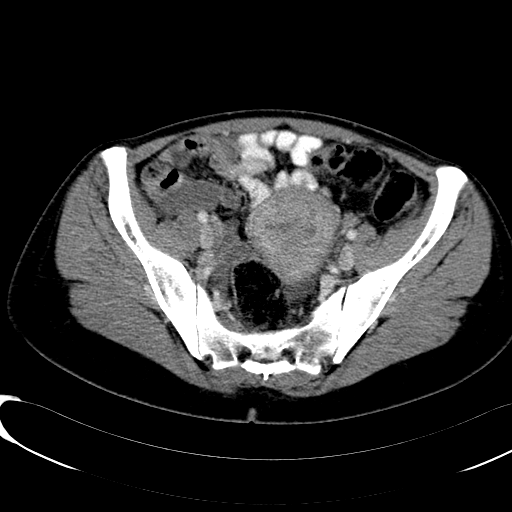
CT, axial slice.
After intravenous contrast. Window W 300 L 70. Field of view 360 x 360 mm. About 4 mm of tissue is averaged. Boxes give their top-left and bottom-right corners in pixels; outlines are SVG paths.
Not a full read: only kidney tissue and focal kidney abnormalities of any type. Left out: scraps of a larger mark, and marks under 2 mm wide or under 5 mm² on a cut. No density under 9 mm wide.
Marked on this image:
The slice lies below the level of the kidneys, by about 9 cm; no kidney tissue is cut.